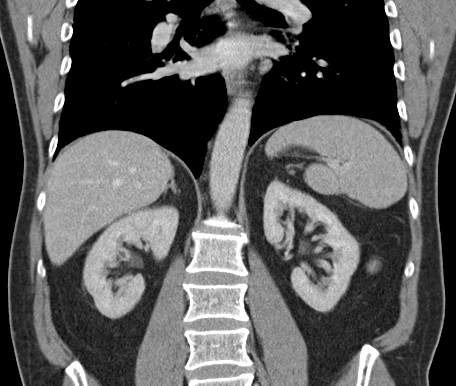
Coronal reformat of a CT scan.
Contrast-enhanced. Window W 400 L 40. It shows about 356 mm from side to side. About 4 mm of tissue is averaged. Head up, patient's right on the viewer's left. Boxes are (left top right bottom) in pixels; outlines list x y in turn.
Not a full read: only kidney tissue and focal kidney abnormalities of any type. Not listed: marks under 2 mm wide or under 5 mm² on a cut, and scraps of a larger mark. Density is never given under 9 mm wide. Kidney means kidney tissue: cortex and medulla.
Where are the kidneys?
Right kidney tissue: outline (160 208 170 208 177 212 179 215 176 233 168 253 163 257 157 257 152 249 151 244 147 240 140 237 135 242 125 242 122 245 117 259 106 267 107 279 110 282 110 287 114 295 116 295 120 289 134 276 142 277 145 282 144 291 139 301 131 311 122 317 109 318 100 312 96 307 94 299 85 286 84 268 88 254 96 241 110 225 126 216). Left kidney tissue: outline (274 182 280 182 294 190 315 198 335 215 359 244 358 265 351 276 349 285 345 293 332 310 329 312 317 312 296 293 292 284 292 274 295 269 302 267 307 272 311 282 316 285 323 287 331 273 333 265 333 250 324 239 324 231 320 227 315 225 316 223 314 221 305 216 301 211 295 207 292 209 286 208 282 214 282 226 287 227 288 232 277 243 272 243 268 240 264 231 264 201 265 195 270 184).
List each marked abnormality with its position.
No focal abnormality is marked in either kidney on this image.